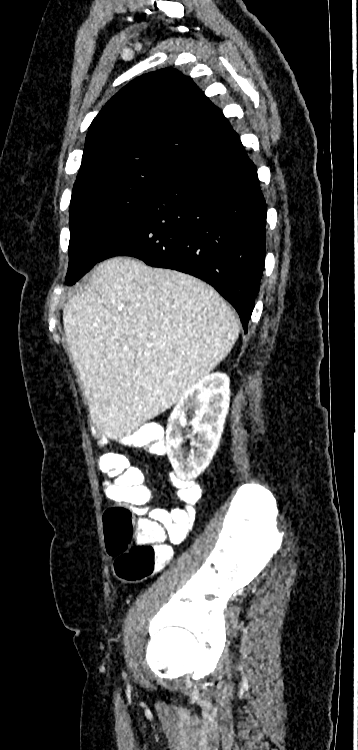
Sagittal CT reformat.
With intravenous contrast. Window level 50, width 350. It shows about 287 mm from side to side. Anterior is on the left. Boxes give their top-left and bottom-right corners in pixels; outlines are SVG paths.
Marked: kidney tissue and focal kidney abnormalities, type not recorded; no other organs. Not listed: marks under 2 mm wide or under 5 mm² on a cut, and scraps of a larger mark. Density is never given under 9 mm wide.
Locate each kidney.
Right kidney x1=163 y1=371 x2=232 y2=483.
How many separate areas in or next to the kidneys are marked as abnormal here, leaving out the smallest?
None to list on this cut.